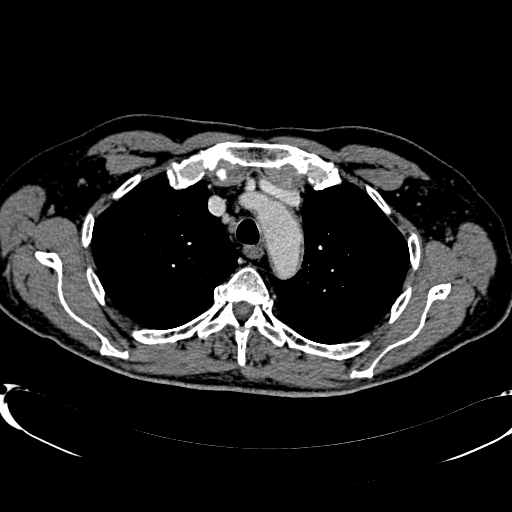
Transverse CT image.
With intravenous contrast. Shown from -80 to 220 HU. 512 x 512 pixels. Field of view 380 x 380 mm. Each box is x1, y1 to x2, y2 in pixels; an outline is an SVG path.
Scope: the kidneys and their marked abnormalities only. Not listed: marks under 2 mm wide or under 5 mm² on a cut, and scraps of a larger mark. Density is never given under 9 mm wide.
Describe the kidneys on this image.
The slice lies above the level of the kidney, by roughly 26 cm; no kidney tissue is cut.